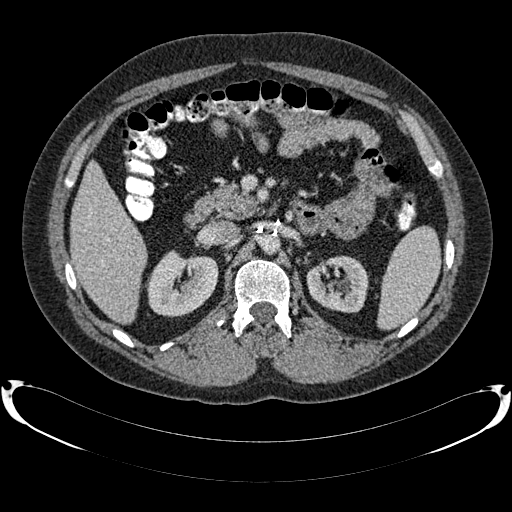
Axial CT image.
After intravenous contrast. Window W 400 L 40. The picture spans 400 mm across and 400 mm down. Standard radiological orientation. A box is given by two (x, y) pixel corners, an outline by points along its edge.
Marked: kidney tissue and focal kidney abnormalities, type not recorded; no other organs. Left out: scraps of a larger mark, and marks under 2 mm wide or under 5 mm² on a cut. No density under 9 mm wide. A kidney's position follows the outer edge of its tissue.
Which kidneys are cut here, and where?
The right renal parenchyma is at (146, 249)-(220, 319); the slice crosses its upper third. The left renal parenchyma is at (305, 254)-(369, 314).
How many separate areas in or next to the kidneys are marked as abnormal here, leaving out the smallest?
None.
No focal abnormality is recorded in either kidney on this cut.